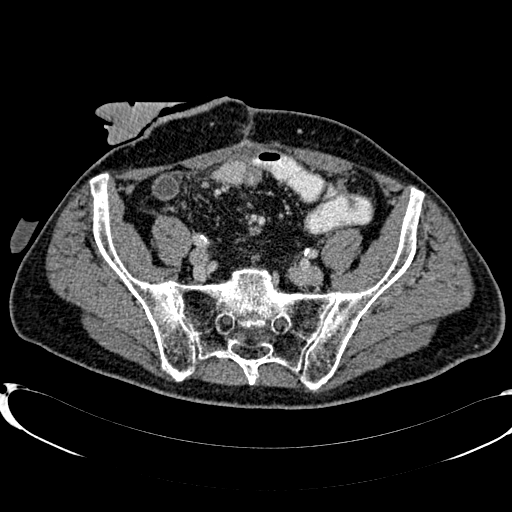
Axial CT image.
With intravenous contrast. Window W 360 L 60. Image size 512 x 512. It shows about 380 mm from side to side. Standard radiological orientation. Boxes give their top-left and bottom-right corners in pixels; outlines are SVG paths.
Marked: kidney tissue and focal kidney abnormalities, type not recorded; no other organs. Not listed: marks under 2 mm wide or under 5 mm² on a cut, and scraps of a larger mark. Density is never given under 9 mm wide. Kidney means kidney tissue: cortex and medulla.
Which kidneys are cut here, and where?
The slice lies below the level of the kidney, by roughly 6 cm; no kidney tissue is cut.
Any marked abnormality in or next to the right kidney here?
No.
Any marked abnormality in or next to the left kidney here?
No.